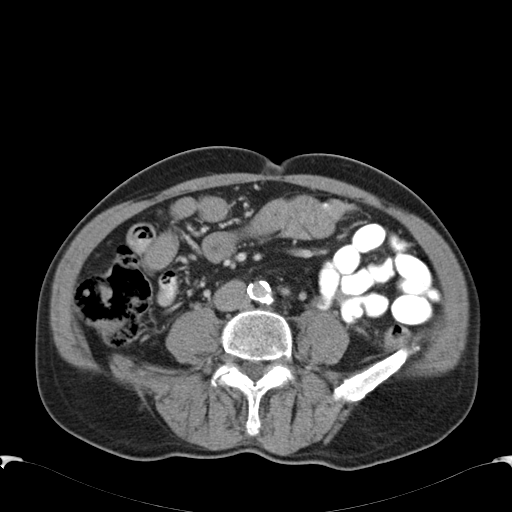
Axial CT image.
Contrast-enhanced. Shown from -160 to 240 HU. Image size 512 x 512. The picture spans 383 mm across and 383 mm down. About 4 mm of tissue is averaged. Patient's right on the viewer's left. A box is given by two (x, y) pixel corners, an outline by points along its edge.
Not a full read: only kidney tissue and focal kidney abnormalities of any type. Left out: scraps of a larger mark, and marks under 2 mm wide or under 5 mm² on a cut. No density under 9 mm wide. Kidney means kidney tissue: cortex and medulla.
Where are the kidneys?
The slice lies below the level of the kidneys, by less than 3 cm; no kidney tissue is cut.
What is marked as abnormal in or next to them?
None.